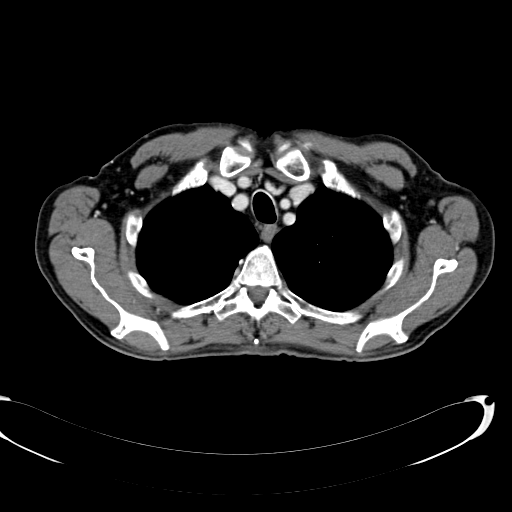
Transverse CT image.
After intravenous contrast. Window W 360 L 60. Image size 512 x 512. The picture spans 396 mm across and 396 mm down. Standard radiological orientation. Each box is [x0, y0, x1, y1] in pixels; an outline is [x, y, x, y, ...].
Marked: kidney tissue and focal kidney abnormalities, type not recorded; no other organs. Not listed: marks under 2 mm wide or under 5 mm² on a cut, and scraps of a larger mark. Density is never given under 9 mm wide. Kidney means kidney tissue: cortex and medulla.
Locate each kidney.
The slice lies above the level of the kidney, by about 23 cm; no kidney tissue is cut.
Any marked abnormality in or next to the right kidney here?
No.
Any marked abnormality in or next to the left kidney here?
No.